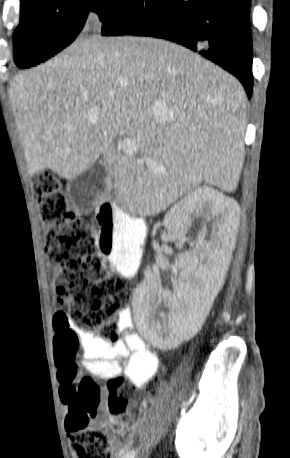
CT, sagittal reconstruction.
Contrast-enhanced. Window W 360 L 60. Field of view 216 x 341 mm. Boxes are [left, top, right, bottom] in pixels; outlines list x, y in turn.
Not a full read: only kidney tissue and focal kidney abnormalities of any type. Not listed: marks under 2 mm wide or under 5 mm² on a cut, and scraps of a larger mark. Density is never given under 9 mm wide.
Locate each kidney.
Right kidney tissue: [130, 185, 242, 351].
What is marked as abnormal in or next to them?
No abnormality is recorded in the right kidney on this cut.